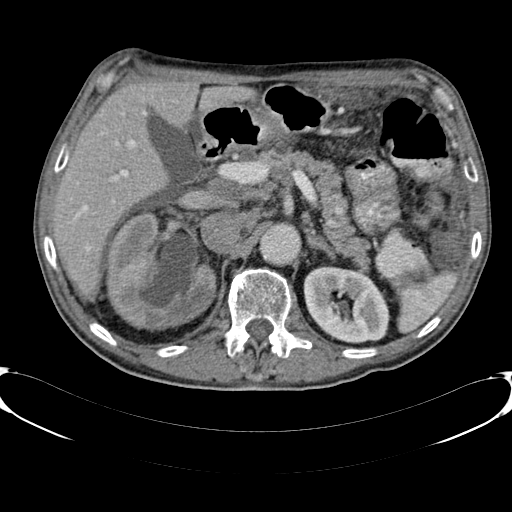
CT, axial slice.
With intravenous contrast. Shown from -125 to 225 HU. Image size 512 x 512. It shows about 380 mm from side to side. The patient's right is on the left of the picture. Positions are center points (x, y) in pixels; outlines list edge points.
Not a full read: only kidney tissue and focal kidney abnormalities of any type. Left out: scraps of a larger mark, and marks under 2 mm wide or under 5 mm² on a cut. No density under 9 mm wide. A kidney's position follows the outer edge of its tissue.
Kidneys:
Right kidney tissue: in two parts, outline (141, 214) (152, 214) (158, 221) (158, 235) (156, 237) (154, 244) (148, 250) (148, 258) (152, 262) (153, 279) (143, 294) (143, 296) (146, 302) (155, 308) (167, 307) (165, 311) (155, 312) (145, 320) (145, 324) (150, 328) (149, 330) (144, 328) (134, 328) (118, 317) (108, 297) (107, 270) (105, 268) (105, 260) (112, 239) (127, 221) and outline (201, 267) (207, 267) (211, 271) (214, 277) (215, 285) (213, 286) (211, 283) (207, 281) (204, 281) (190, 295) (182, 297) (182, 293) (185, 291) (184, 290) (190, 279) (195, 272). Left kidney tissue: outline (321, 266) (335, 266) (335, 268) (351, 268) (347, 269) (355, 270) (355, 272) (364, 273) (373, 281) (381, 293) (386, 308) (388, 308) (388, 329) (385, 335) (382, 336) (382, 338) (378, 338) (377, 341) (375, 339) (372, 342) (371, 340) (367, 340) (364, 342) (344, 342) (335, 339) (323, 332) (313, 321) (307, 307) (304, 282) (306, 278) (314, 272) (312, 270) (326, 268).
- Lesion of the right kidney, posteromedial part, 58 x 21 mm, outline (203, 281) (208, 281) (213, 284) (213, 298) (208, 308) (202, 314) (196, 317) (191, 322) (177, 328) (157, 330) (150, 329) (145, 325) (145, 319) (151, 314) (157, 311) (164, 311) (177, 299) (189, 295); about 40 HU inside.
No focal abnormality is marked in the left kidney on this image.